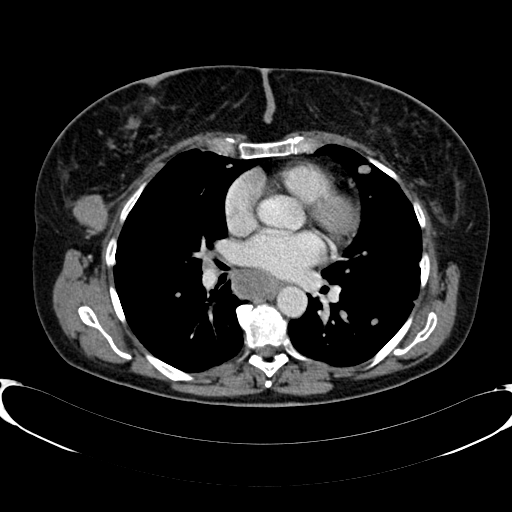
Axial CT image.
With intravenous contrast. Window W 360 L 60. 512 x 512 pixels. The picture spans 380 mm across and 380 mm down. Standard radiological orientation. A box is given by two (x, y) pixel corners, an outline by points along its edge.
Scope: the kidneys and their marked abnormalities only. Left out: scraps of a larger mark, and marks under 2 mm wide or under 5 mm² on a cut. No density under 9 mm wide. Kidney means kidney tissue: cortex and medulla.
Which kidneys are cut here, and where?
The slice lies above the level of the kidneys, by about 9 cm; no kidney tissue is cut.
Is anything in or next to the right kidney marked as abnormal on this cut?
No.
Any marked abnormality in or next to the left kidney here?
No.